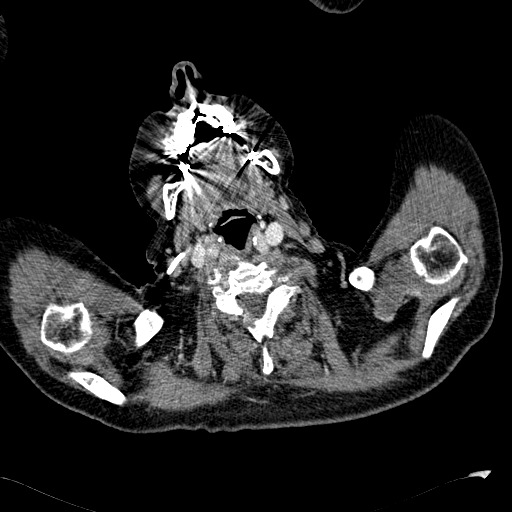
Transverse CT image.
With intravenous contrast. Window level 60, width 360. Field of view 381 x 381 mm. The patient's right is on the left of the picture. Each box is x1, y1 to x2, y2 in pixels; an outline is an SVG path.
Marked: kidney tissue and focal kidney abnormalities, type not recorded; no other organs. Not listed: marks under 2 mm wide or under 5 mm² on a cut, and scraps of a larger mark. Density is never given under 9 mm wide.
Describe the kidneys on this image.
This slice is roughly 23 cm above the level of the kidneys and shows no kidney.